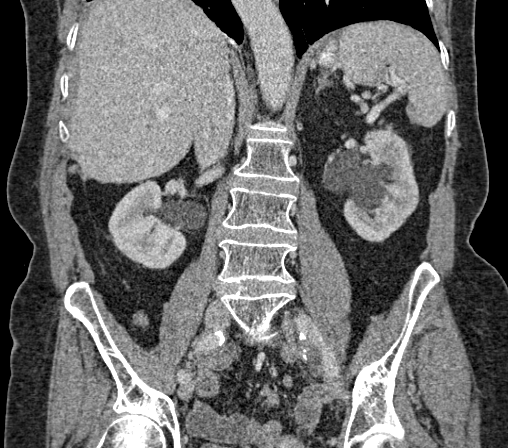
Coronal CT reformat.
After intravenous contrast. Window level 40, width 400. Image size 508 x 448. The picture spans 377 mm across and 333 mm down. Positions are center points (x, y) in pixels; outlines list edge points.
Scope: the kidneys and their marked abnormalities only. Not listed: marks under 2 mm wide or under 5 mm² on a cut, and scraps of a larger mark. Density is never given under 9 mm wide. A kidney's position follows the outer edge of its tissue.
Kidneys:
Right kidney tissue: outline (146, 181) (155, 182) (160, 187) (158, 200) (146, 212) (147, 215) (152, 215) (157, 219) (157, 225) (151, 231) (152, 233) (155, 235) (158, 231) (158, 226) (164, 225) (183, 233) (185, 240) (185, 246) (177, 259) (170, 265) (162, 268) (151, 267) (130, 259) (115, 245) (109, 228) (109, 221) (114, 214) (115, 208) (122, 198). Left kidney tissue: outline (376, 131) (387, 132) (389, 134) (394, 135) (400, 138) (406, 144) (411, 158) (411, 163) (415, 175) (415, 181) (419, 189) (419, 203) (403, 224) (393, 234) (384, 240) (368, 241) (363, 239) (346, 219) (345, 206) (347, 201) (354, 201) (360, 207) (366, 208) (370, 212) (374, 212) (383, 205) (384, 198) (392, 192) (392, 191) (387, 185) (393, 171) (388, 166) (382, 165) (371, 158) (365, 146) (367, 135).
No focal lesion is recorded in either kidney on this cut.